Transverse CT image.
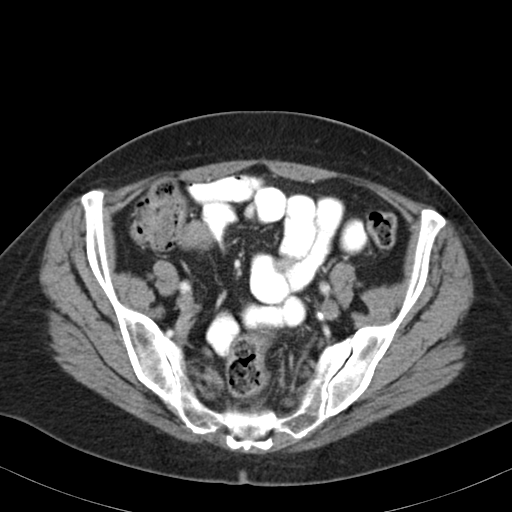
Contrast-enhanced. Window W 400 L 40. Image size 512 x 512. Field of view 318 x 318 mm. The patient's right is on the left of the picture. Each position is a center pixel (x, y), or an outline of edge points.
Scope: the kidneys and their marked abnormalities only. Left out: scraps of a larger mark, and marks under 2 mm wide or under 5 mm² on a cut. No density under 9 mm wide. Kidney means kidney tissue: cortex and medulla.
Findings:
This slice is roughly 11 cm below the level of the kidneys and shows no kidney.